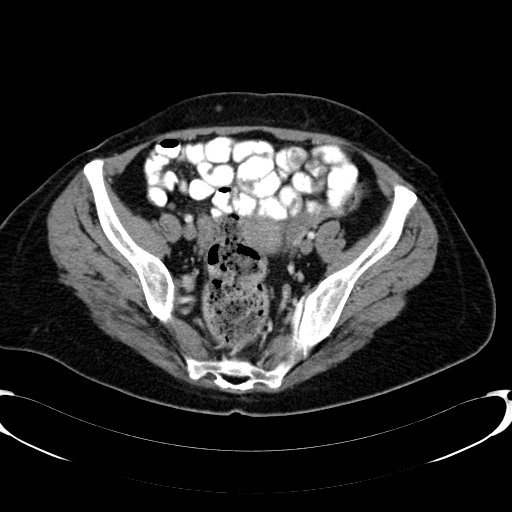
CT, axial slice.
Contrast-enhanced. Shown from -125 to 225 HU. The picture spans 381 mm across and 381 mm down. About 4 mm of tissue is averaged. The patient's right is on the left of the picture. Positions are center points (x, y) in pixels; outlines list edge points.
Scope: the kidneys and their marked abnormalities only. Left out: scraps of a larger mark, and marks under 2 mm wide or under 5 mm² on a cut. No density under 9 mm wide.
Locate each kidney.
No kidney is on this slice, which lies about 9 cm below the level of the kidneys.
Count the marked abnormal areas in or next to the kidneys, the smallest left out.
None.